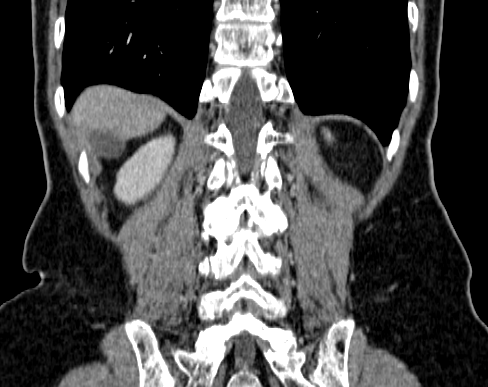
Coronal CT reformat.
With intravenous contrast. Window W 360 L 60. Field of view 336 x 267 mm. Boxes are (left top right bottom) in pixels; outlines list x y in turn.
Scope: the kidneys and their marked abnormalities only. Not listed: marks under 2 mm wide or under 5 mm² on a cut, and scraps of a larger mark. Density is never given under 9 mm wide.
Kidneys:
Right kidney (113 135 177 204). Left kidney (322 127 334 141).
No focal abnormality is marked in either kidney on this image.